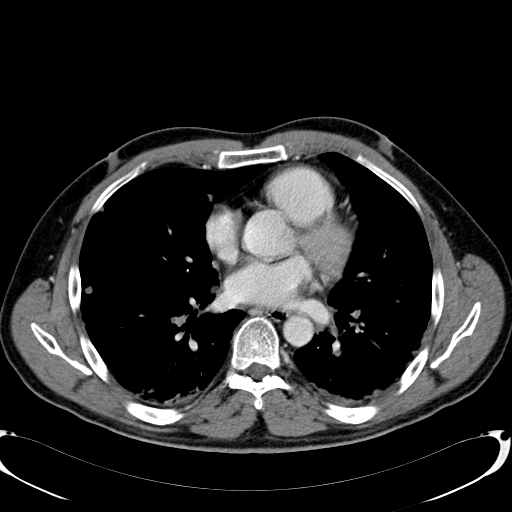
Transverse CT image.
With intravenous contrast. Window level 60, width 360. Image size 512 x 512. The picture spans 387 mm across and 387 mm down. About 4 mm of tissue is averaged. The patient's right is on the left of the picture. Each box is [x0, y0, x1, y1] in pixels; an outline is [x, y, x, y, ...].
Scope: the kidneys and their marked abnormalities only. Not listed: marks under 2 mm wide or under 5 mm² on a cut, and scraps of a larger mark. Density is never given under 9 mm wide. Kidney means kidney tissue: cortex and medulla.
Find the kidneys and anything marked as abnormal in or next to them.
The slice lies above the level of the kidney, by about 11 cm; no kidney tissue is cut.